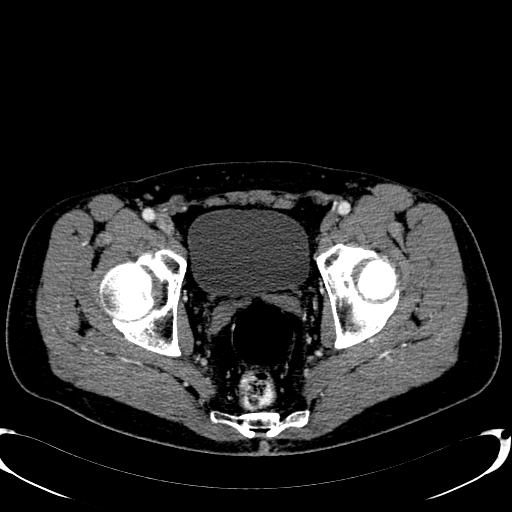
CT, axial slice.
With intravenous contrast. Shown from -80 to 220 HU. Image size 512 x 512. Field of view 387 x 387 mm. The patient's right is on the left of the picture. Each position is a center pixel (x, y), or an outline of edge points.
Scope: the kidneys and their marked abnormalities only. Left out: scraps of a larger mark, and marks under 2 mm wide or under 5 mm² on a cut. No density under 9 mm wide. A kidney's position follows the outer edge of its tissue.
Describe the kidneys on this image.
The slice lies below the level of the kidney, by about 20 cm; no kidney tissue is cut.